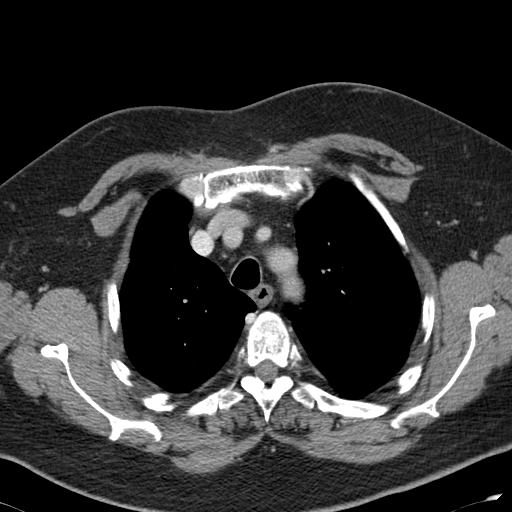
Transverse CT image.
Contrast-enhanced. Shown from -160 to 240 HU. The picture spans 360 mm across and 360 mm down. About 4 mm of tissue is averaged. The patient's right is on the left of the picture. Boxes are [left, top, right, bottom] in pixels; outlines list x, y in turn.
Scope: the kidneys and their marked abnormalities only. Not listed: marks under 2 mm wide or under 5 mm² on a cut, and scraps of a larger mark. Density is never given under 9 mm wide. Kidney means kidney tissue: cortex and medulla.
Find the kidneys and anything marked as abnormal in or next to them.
The slice lies above the level of the kidneys, by about 21 cm; no kidney tissue is cut.